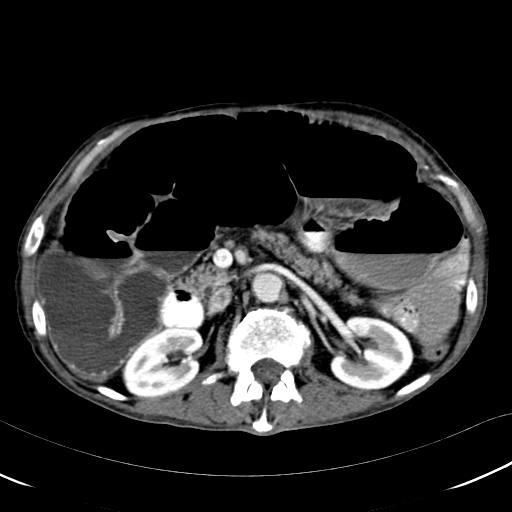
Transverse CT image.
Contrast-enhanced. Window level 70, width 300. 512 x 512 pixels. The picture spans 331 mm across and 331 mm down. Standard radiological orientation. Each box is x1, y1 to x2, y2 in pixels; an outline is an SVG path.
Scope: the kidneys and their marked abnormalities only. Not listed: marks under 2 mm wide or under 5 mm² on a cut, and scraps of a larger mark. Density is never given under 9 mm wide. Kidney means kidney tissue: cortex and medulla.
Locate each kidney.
The right renal parenchyma is at x1=123 y1=328 x2=205 y2=398. The left renal parenchyma is at x1=329 y1=316 x2=415 y2=391, cut through its middle third.
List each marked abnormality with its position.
No lesion is recorded in either kidney on this cut.